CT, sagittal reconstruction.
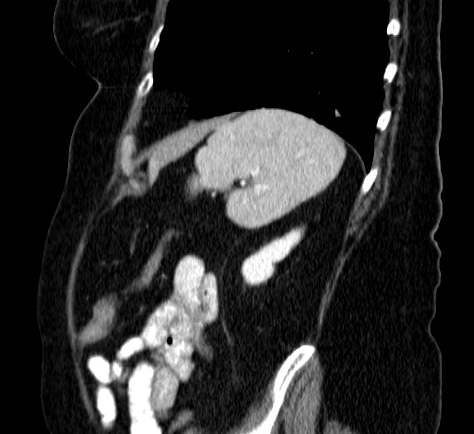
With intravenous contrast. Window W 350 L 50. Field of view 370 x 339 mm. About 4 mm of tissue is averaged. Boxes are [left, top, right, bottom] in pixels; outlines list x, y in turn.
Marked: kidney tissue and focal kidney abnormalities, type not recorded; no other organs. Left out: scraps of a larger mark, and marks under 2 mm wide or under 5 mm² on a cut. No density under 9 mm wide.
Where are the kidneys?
Left kidney tissue: outline [299, 230, 302, 231, 301, 240, 283, 260, 275, 265, 274, 272, 270, 278, 256, 285, 252, 285, 247, 282, 242, 274, 243, 263, 251, 255, 257, 252, 265, 245, 274, 240, 283, 238, 285, 235, 290, 234, 292, 231].
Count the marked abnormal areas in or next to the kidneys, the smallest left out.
None.
No abnormality is recorded in the left kidney on this cut.